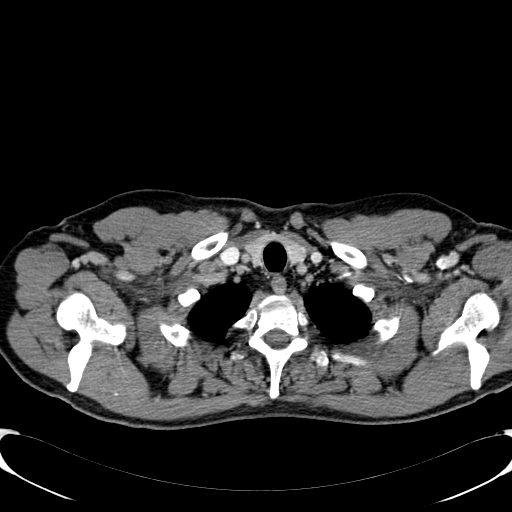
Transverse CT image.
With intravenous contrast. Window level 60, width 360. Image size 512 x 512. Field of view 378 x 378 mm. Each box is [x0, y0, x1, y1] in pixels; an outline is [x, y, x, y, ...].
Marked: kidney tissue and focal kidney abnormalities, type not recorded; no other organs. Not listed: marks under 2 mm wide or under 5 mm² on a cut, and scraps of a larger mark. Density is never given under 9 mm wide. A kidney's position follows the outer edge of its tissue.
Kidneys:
This slice is roughly 28 cm above the level of the kidney and shows no kidney.